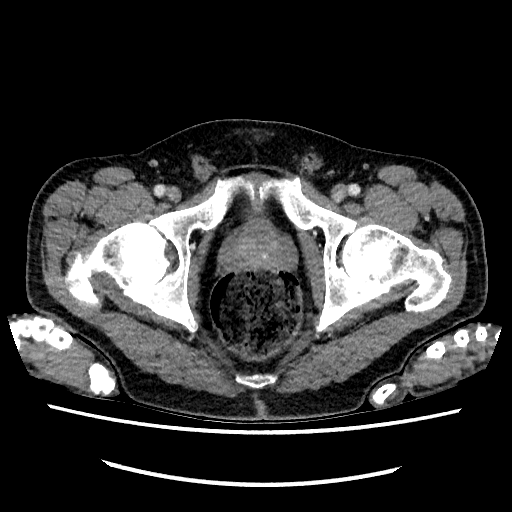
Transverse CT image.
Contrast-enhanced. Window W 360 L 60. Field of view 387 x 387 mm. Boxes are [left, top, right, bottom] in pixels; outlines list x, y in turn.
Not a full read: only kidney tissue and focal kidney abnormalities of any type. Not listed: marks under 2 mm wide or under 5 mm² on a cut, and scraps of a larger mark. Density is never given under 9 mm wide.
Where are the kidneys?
The slice lies below the level of the kidney, by roughly 19 cm; no kidney tissue is cut.
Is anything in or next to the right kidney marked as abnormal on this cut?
No.
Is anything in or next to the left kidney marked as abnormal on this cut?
No.